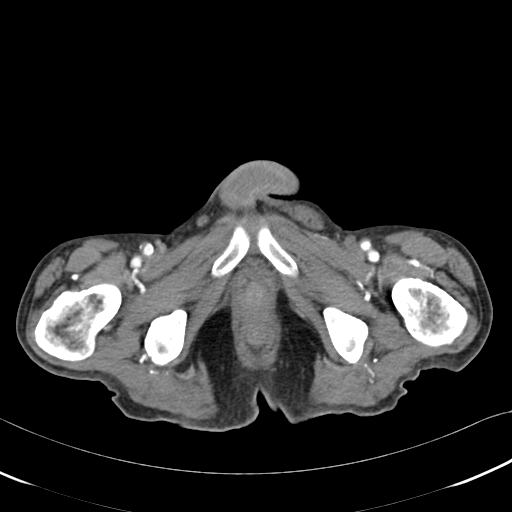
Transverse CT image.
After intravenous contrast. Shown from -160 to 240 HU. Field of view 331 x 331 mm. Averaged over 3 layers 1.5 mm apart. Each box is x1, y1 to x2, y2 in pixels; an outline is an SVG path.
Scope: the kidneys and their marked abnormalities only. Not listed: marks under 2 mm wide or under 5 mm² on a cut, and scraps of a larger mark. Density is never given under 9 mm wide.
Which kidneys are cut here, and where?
No kidney is on this slice, which lies about 23 cm below the level of the kidneys.
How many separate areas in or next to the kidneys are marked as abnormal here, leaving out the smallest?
None.